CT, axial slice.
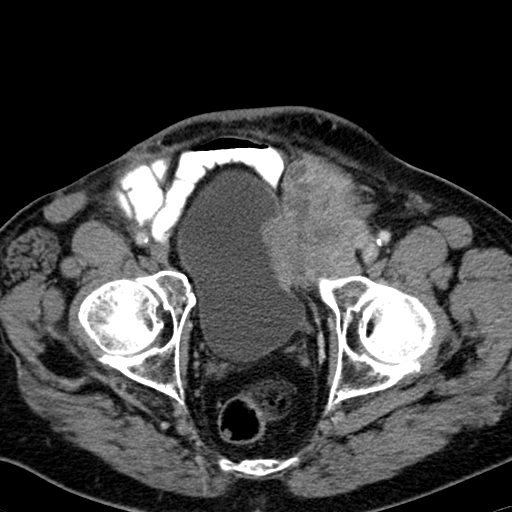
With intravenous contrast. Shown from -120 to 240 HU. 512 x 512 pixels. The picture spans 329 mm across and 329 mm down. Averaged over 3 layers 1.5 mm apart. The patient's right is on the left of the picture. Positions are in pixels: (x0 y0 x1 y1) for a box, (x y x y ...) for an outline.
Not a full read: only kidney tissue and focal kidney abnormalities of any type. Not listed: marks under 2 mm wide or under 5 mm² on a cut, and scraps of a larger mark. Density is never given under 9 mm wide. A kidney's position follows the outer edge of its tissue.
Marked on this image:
No kidney is on this slice, which lies roughly 15 cm below the level of the kidneys.